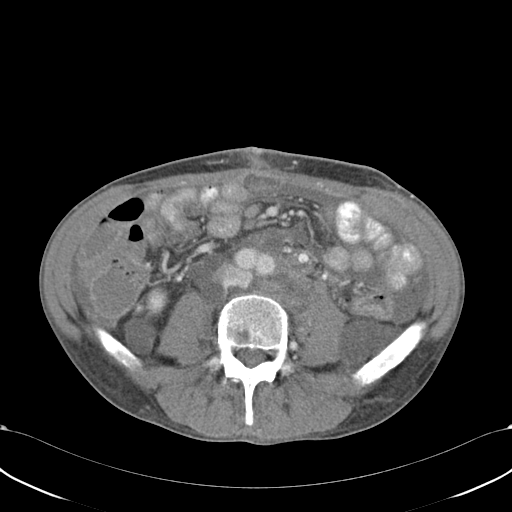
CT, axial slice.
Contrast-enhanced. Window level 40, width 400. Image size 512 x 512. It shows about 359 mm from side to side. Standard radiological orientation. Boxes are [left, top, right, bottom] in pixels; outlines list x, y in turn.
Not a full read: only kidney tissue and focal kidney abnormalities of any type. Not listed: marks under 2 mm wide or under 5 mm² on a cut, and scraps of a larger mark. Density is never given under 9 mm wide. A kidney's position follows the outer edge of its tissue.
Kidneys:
Right kidney [145, 286, 170, 317], cut through its lower pole. No left kidney on this image.
No focal abnormality is recorded in the right kidney on this cut.